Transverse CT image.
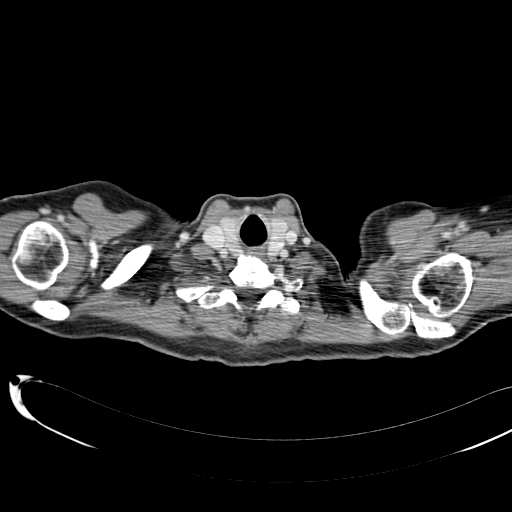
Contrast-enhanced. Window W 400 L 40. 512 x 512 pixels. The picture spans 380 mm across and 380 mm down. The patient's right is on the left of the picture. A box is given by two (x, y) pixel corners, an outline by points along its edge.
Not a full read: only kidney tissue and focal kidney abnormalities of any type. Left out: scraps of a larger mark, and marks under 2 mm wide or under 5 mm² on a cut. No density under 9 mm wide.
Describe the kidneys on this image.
The slice lies above the level of the kidneys, by about 26 cm; no kidney tissue is cut.